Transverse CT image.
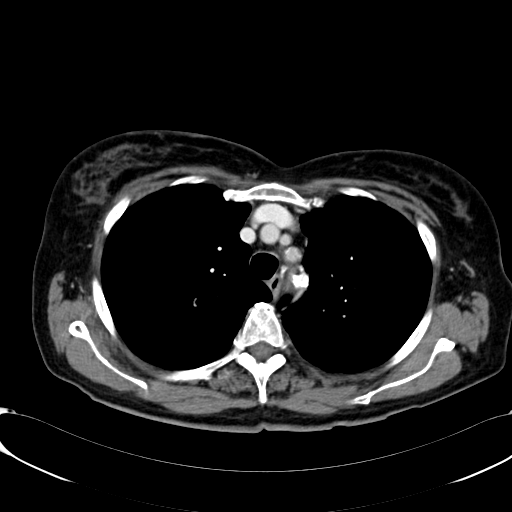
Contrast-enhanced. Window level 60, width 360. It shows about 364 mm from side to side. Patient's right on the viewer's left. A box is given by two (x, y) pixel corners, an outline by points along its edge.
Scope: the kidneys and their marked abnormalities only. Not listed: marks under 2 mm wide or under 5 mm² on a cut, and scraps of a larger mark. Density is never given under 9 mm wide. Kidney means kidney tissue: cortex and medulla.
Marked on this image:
The slice lies above the level of the kidneys, by about 22 cm; no kidney tissue is cut.